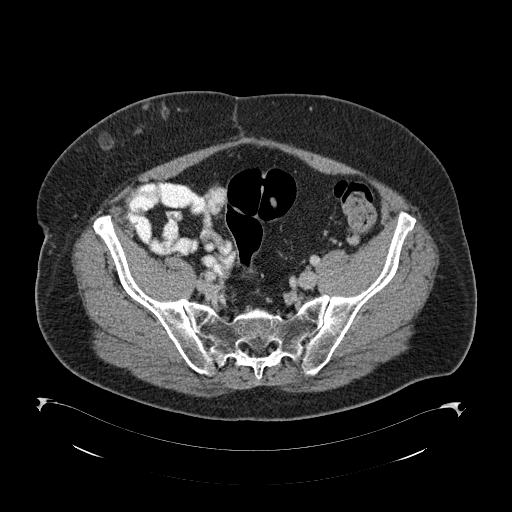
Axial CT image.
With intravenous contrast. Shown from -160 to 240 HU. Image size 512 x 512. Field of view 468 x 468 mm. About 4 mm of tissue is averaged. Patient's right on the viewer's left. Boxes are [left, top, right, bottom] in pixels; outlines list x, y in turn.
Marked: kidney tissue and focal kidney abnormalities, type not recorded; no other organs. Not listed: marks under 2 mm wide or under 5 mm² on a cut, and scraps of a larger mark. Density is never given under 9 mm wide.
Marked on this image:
No kidney is on this slice, which lies roughly 13 cm below the level of the kidneys.